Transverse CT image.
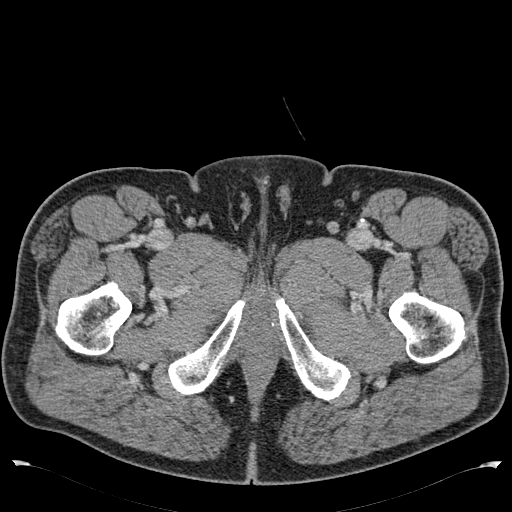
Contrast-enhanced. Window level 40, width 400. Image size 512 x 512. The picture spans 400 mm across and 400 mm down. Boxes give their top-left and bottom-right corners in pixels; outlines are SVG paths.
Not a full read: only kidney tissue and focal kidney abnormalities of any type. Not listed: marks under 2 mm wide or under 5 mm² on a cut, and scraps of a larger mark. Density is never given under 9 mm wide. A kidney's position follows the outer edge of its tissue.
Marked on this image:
The slice lies below the level of the kidneys, by roughly 22 cm; no kidney tissue is cut.